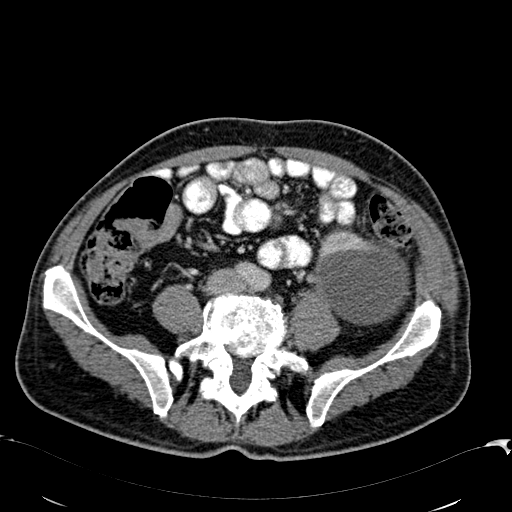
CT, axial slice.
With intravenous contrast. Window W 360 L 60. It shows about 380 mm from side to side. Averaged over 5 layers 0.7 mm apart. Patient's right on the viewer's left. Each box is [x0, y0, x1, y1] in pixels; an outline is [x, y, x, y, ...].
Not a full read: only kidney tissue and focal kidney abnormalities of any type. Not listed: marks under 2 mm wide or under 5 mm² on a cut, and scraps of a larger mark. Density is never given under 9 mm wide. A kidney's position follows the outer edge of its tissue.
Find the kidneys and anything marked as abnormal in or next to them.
No right kidney on this image. Left kidney tissue: outline [338, 233, 350, 233, 356, 235, 367, 240, 371, 245, 355, 248, 345, 248, 341, 250, 334, 250, 330, 253, 321, 255, 322, 248, 326, 239, 331, 235].
Abnormality of the left kidney, 7.0 x 6.0 cm, outline [368, 245, 376, 245, 394, 255, 403, 265, 405, 273, 405, 294, 401, 307, 392, 318, 376, 324, 351, 322, 337, 315, 326, 303, 320, 290, 317, 278, 317, 265, 319, 258, 323, 254, 329, 253, 333, 250, 362, 247]; average density 20 HU, hypodense to the adjacent parenchyma (105 HU).